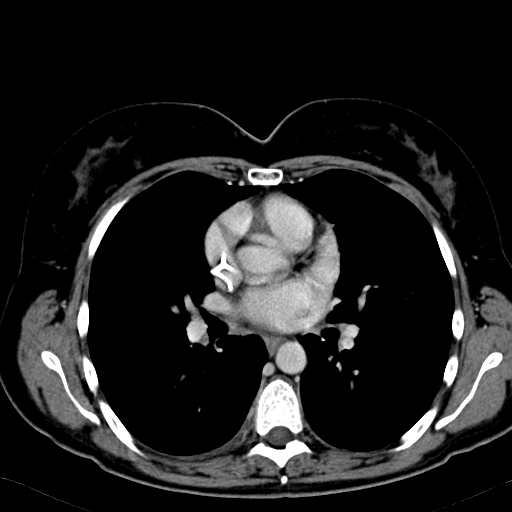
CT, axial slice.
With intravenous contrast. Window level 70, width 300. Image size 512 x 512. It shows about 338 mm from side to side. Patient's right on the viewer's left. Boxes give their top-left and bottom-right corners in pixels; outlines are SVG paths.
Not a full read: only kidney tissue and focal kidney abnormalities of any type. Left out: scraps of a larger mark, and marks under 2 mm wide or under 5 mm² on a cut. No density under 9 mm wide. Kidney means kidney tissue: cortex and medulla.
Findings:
No kidney is on this slice, which lies roughly 11 cm above the level of the kidneys.